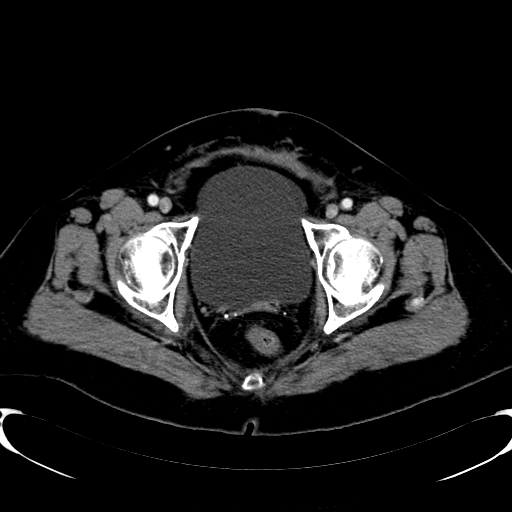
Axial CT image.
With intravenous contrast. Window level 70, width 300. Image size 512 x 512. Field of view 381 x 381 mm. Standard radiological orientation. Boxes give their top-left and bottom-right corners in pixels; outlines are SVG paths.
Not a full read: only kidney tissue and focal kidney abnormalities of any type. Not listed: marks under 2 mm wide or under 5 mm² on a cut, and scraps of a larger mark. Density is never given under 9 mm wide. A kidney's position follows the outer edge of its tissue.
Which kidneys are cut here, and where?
This slice is about 16 cm below the level of the kidneys and shows no kidney.
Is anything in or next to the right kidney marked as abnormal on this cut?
No.
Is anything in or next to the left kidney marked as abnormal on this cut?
No.